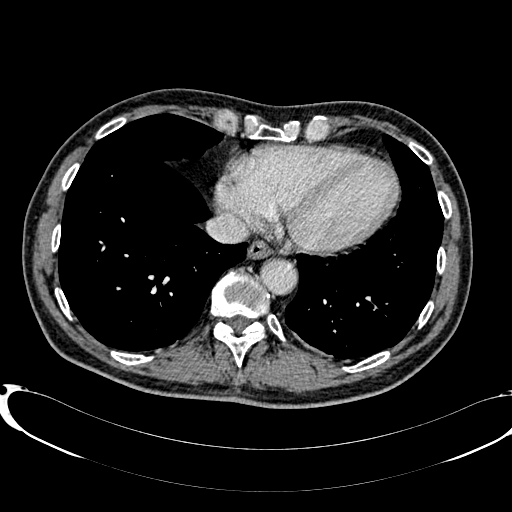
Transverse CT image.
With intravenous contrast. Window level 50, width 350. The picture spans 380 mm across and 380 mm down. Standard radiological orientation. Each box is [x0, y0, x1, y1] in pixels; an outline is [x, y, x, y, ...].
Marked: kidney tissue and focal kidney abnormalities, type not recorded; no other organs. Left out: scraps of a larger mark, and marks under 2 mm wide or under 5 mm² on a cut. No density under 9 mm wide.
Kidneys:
This slice is roughly 11 cm above the level of the kidney and shows no kidney.